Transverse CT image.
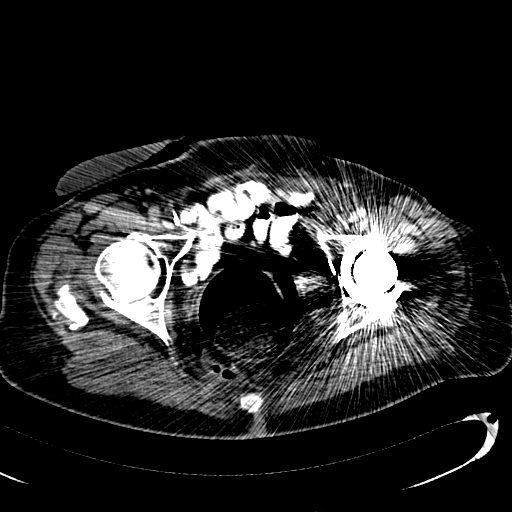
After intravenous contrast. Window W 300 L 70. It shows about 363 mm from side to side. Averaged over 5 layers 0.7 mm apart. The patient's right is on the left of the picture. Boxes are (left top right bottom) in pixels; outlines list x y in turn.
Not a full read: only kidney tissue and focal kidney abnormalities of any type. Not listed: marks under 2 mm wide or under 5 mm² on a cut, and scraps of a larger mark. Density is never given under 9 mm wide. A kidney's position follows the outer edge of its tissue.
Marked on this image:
This slice is about 13 cm below the level of the kidneys and shows no kidney.